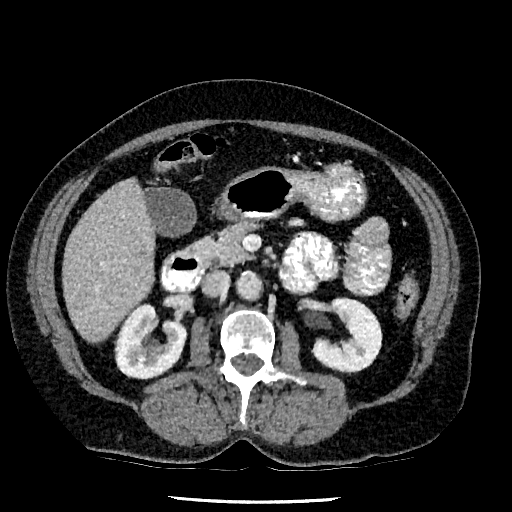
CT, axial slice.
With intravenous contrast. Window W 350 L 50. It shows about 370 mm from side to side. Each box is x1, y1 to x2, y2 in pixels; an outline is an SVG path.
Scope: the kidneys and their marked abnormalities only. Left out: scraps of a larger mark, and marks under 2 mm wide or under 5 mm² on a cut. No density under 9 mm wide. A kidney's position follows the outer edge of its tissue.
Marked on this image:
The right renal parenchyma is at x1=115 y1=303 x2=188 y2=380. Left kidney x1=312 y1=297 x2=384 y2=373; the slice crosses its middle third.
No lesion is recorded in either kidney on this cut.